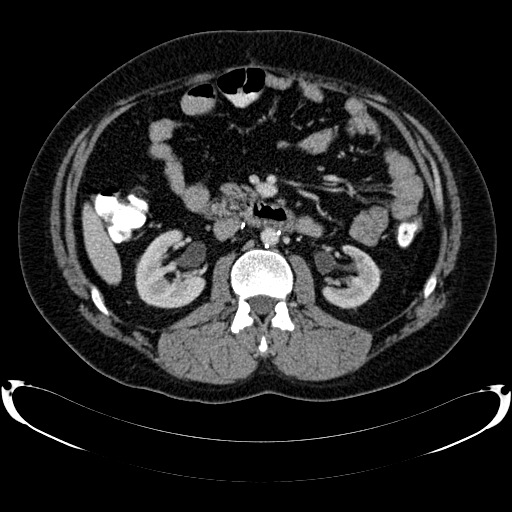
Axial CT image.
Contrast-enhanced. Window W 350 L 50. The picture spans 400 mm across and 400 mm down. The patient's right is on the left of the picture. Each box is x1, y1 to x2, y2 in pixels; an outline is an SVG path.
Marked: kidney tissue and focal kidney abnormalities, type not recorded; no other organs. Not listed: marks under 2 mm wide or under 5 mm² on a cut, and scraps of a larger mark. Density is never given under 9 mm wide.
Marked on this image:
Right kidney tissue: outline M173 230H178L182 233V239L180 240V242H176L173 244L165 253L163 261L161 262V267L165 270L164 277L170 283H173L178 282L179 280L182 282L188 276L195 275L200 276L204 279L205 285L201 293L195 300L188 303L187 305L173 308H164L150 305L149 303L142 300L137 288V266L138 262L140 261L143 253L146 251L148 246L161 234L172 232Z, at the level of its interpolar region. Left kidney tissue: outline M344 245H351L365 252L375 262L380 272V284L378 289L368 301L357 307H341L335 305L330 302L324 295V289L326 287L345 288L358 274L355 262L342 250Z, cut through its interpolar region.
No focal lesion is recorded in either kidney on this cut.